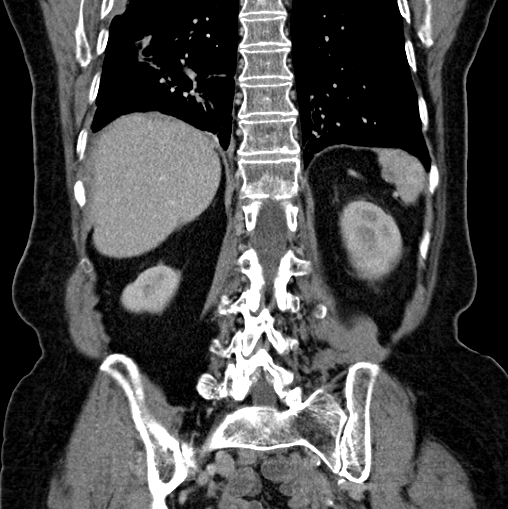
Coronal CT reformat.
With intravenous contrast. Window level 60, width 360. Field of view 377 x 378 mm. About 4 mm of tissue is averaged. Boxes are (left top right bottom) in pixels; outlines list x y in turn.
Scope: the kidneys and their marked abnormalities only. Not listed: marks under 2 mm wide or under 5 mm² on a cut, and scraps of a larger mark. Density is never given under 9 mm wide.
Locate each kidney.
Right kidney tissue: (120 262 181 314). Left kidney tissue: (339 199 403 282).
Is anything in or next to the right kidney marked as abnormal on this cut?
No. The right kidney shows no marked focal abnormality here.
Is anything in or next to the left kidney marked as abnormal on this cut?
No. No focal abnormality is marked in the left kidney on this image.